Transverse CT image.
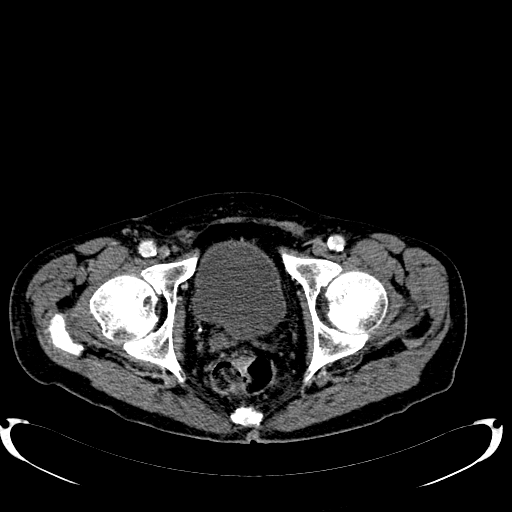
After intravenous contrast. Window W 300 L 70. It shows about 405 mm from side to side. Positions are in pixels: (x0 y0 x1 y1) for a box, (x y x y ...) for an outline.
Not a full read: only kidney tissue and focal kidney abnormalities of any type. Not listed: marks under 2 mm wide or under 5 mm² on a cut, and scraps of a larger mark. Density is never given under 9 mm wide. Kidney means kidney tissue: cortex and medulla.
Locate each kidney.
The slice lies below the level of the kidney, by about 15 cm; no kidney tissue is cut.
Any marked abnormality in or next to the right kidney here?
No.
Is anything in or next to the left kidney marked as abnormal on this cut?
No.